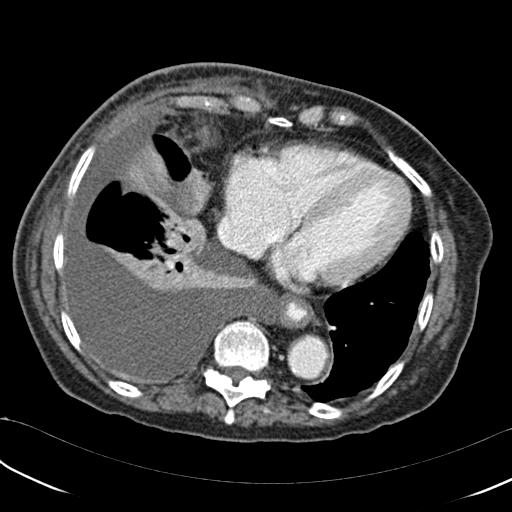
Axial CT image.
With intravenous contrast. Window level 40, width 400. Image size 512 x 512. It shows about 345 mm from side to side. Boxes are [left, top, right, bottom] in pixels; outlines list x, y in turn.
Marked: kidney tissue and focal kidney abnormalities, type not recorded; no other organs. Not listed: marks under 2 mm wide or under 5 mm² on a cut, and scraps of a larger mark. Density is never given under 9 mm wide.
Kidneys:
No kidney is on this slice, which lies about 6 cm above the level of the kidney.